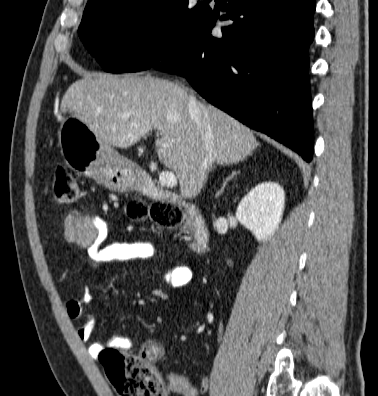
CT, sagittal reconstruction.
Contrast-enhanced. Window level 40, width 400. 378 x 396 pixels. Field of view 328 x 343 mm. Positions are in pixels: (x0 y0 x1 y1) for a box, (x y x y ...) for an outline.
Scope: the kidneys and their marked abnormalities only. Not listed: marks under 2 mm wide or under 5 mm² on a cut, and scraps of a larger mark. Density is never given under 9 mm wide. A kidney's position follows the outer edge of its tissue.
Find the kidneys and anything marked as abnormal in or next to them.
Right kidney (234 180 287 244).
The right kidney shows no marked abnormality here.